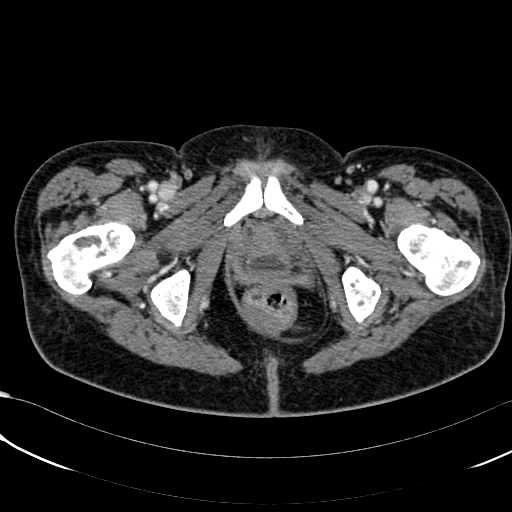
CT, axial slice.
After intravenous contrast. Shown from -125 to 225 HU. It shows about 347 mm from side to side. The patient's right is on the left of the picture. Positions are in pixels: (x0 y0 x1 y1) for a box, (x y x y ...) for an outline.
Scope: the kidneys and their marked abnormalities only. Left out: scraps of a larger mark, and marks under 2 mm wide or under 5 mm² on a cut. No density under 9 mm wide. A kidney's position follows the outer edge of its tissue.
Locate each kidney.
The slice lies below the level of the kidneys, by about 17 cm; no kidney tissue is cut.
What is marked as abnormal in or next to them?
None.